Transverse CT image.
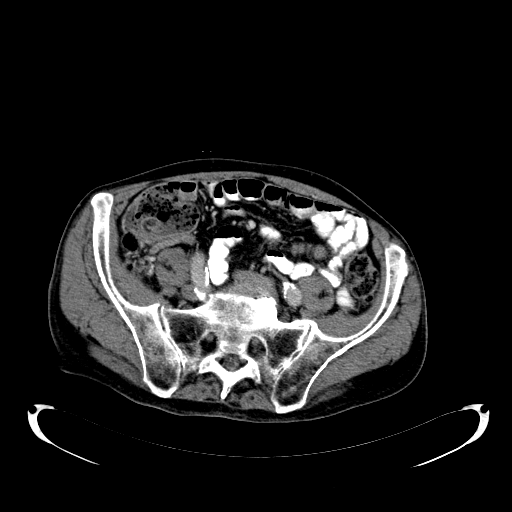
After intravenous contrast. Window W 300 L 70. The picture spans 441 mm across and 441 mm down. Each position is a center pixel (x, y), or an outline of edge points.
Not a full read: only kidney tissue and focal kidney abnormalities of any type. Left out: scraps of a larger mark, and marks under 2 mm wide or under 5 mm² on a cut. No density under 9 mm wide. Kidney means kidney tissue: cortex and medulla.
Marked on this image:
The slice lies below the level of the kidneys, by about 3 cm; no kidney tissue is cut.